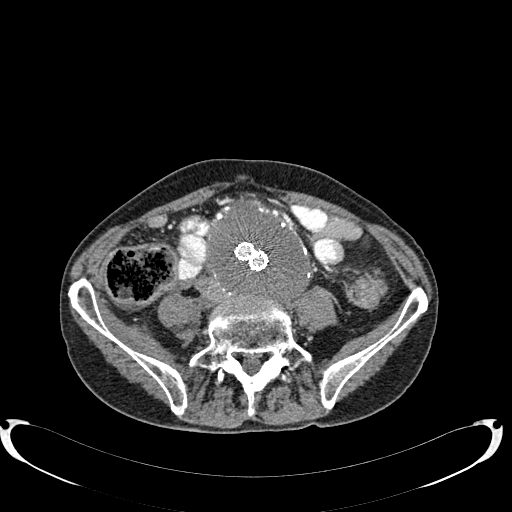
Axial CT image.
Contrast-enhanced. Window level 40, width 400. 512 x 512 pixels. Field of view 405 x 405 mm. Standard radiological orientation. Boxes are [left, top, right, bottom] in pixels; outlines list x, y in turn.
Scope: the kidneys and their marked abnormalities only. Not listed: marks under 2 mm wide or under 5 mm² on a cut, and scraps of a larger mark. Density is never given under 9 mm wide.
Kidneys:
This slice is about 3 cm below the level of the kidney and shows no kidney.